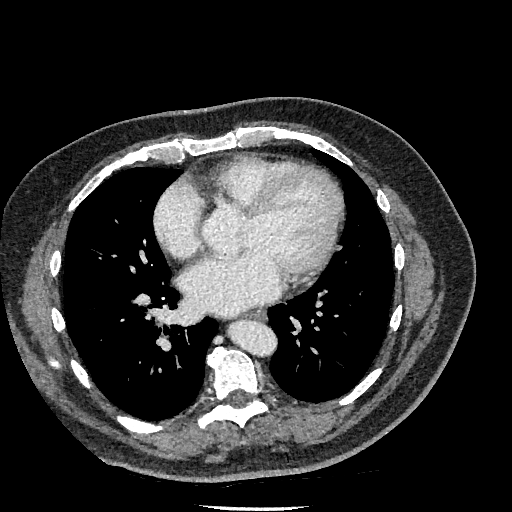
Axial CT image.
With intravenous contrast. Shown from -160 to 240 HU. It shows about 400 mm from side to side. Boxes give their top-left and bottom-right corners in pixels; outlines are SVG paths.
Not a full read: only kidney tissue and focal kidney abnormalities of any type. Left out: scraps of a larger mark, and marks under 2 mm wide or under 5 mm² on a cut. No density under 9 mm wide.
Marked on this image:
The slice lies above the level of the kidney, by roughly 8 cm; no kidney tissue is cut.